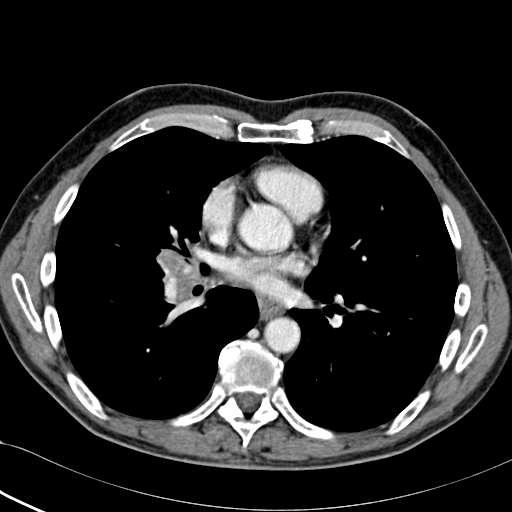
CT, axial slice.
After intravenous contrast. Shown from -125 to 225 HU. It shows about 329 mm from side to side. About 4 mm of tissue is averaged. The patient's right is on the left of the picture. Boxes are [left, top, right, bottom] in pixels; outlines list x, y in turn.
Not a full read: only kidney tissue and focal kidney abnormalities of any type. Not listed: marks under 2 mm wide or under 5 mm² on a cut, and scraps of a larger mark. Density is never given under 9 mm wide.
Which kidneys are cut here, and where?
No kidney is on this slice, which lies roughly 12 cm above the level of the kidney.
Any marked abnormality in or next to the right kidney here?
No.
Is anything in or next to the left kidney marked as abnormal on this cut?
No.